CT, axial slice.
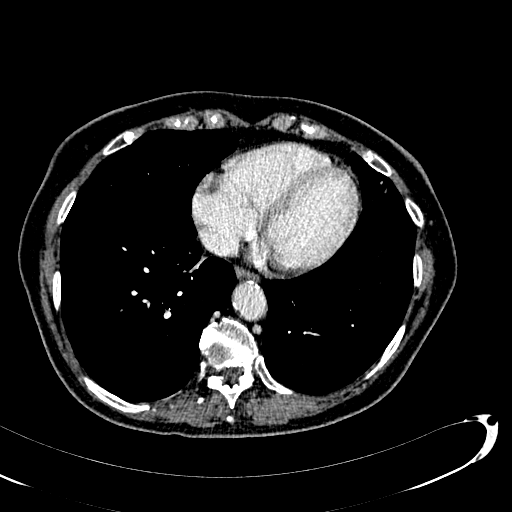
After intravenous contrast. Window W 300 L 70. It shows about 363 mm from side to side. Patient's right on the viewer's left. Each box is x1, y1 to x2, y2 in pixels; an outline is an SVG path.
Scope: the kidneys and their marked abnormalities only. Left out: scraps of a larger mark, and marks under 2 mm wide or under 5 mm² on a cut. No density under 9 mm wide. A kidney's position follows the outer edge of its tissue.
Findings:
This slice is roughly 7 cm above the level of the kidneys and shows no kidney.